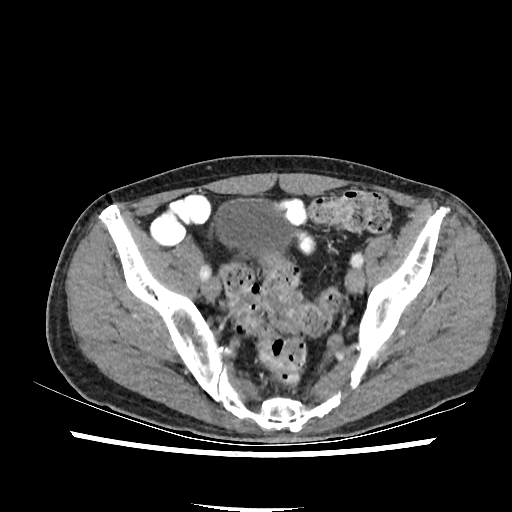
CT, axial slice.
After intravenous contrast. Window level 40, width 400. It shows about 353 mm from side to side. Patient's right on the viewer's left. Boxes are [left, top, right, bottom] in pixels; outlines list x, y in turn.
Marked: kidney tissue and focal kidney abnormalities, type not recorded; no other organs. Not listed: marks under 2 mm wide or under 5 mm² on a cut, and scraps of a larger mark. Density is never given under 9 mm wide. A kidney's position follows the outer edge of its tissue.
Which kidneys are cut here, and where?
No kidney is on this slice, which lies about 12 cm below the level of the kidneys.
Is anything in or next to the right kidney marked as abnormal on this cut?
No.
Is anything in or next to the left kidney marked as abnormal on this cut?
No.